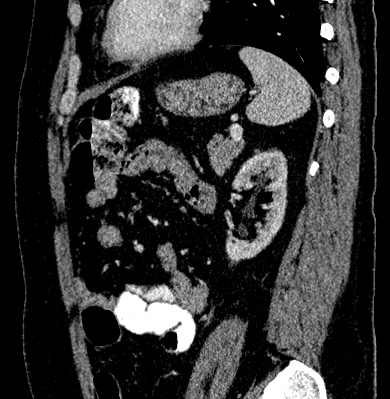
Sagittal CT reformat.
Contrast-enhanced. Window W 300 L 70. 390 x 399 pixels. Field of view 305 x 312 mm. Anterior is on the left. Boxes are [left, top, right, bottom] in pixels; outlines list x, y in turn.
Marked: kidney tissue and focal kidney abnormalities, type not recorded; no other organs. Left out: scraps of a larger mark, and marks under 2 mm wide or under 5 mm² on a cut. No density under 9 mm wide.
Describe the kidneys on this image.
The left renal parenchyma is at [224, 148, 289, 263].
No focal lesion is recorded in the left kidney on this cut.